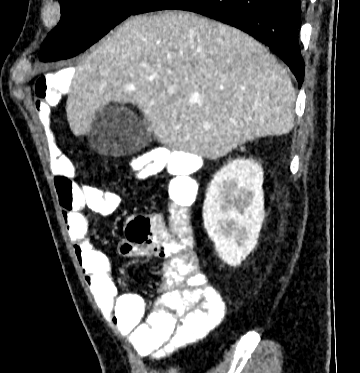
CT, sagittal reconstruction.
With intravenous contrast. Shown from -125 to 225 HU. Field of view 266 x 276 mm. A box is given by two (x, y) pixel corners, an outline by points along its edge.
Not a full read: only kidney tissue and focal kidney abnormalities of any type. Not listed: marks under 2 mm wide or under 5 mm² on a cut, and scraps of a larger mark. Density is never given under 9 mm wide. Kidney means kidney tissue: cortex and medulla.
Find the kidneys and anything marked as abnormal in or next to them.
Right kidney tissue: (202, 158)-(267, 266).
No lesion is recorded in the right kidney on this cut.